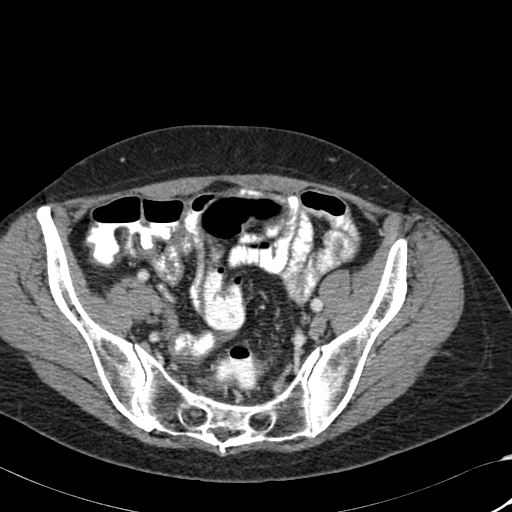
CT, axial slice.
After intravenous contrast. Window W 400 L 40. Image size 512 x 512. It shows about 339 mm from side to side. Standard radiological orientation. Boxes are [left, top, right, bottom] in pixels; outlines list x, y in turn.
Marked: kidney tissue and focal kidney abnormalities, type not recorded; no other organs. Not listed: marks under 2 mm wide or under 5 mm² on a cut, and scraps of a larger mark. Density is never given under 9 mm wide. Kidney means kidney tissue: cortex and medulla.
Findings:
The slice lies below the level of the kidney, by about 10 cm; no kidney tissue is cut.